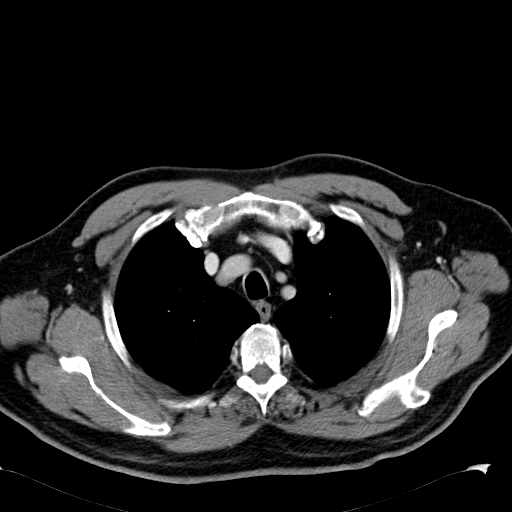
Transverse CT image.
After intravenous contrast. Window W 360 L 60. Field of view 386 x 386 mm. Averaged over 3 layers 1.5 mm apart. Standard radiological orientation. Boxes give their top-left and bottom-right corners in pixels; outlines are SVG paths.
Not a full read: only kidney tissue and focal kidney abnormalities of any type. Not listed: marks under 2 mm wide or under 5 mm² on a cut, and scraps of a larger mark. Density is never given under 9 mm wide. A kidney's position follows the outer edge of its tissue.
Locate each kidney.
No kidney is on this slice, which lies about 27 cm above the level of the kidney.
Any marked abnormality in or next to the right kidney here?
No.
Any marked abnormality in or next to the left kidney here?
No.